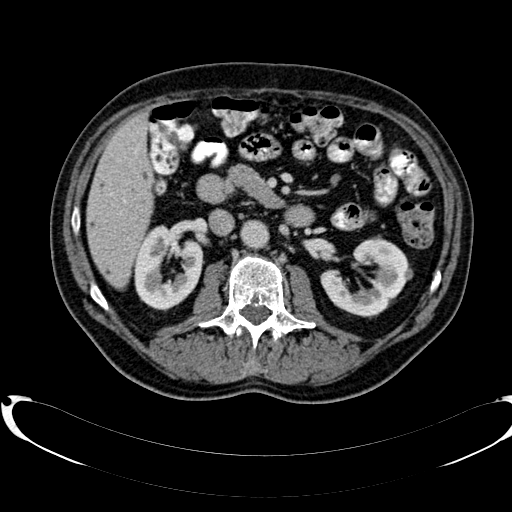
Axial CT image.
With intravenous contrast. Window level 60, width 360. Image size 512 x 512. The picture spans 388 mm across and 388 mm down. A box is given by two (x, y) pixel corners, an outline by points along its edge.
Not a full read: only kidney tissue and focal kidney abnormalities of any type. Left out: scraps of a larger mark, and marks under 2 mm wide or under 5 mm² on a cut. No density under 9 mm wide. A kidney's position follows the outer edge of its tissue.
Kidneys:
The right renal parenchyma is at (134, 224)-(205, 312). Left kidney tissue: outline (375, 236) (379, 236) (383, 240) (389, 241) (390, 243) (396, 245) (404, 253) (406, 260) (408, 261) (408, 269) (404, 273) (404, 275) (407, 281) (405, 283) (404, 288) (396, 297) (391, 297) (387, 299) (387, 309) (377, 315) (366, 317) (365, 315) (352, 314) (349, 311) (340, 309) (336, 306) (327, 296) (326, 291) (322, 285) (321, 276) (323, 272) (333, 269) (334, 271) (339, 272) (340, 276) (346, 282) (348, 289) (352, 293) (357, 293) (362, 289) (370, 289) (372, 287) (371, 280) (376, 276) (377, 265) (374, 263) (360, 263) (355, 259) (354, 252) (355, 248) (360, 243).
10 x 7 mm lesion of the left kidney, posterolateral part, at (386, 296)-(399, 309). Lesion of the left kidney, lateral part, 8 x 7 mm, at (403, 268)-(415, 280).
No lesion is recorded in the right kidney on this cut.